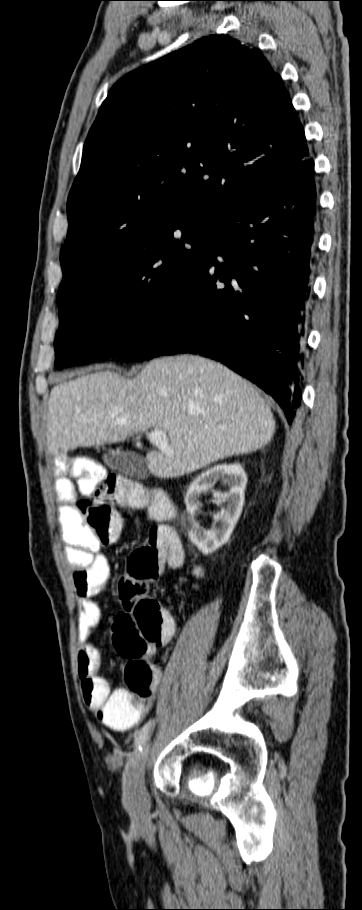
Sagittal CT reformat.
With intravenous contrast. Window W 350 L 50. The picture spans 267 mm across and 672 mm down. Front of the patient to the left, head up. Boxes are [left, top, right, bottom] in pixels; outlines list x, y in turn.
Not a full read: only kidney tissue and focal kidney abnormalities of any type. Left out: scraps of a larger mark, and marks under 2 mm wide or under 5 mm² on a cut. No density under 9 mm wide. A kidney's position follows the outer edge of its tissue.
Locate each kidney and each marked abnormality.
Right kidney tissue: outline [225, 463, 227, 465, 230, 463, 239, 463, 244, 468, 247, 475, 247, 483, 245, 487, 245, 502, 242, 507, 242, 512, 236, 523, 232, 538, 225, 545, 219, 547, 216, 551, 206, 555, 194, 545, 192, 540, 188, 536, 188, 533, 193, 527, 193, 518, 190, 515, 190, 513, 185, 509, 186, 496, 190, 486, 201, 473, 215, 465, 222, 465].
[{"finding": "lesion", "kidney": "right", "site": "anterior part", "size": "18 mm", "density": "about 10 HU inside, close to water in density", "location": "[174, 509, 194, 535]"}]